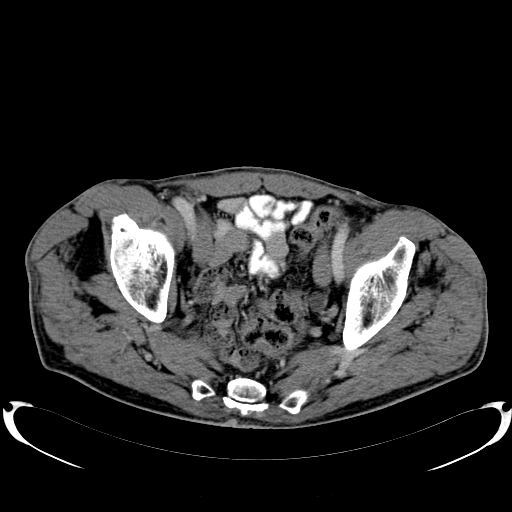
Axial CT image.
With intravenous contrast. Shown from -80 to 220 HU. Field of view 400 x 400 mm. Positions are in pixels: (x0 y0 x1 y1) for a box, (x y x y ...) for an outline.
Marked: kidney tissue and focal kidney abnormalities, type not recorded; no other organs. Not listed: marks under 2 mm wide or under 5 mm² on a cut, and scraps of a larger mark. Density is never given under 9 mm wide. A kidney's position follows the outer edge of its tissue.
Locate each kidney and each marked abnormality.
The slice lies below the level of the kidneys, by about 11 cm; no kidney tissue is cut.